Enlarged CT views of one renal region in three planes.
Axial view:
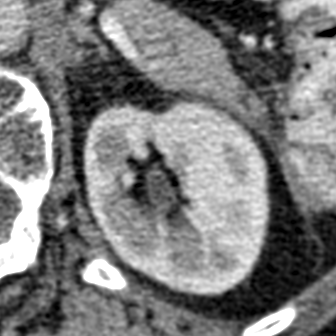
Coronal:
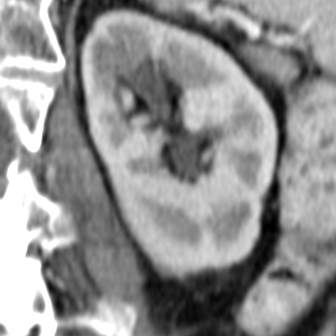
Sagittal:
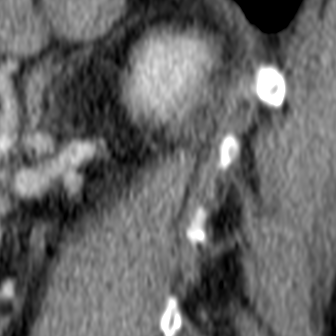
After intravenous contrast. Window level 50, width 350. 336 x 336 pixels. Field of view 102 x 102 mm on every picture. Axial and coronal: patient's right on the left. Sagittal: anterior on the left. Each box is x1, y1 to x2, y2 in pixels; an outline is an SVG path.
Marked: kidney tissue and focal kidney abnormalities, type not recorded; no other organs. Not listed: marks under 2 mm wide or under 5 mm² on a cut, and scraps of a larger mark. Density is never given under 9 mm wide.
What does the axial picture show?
The left renal parenchyma is at x1=79 y1=99 x2=271 y2=298.
No focal abnormality is marked in the left kidney on this image.
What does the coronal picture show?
Left kidney tissue: x1=77 y1=1 x2=282 y2=271.
No lesion is recorded in the left kidney on this cut.
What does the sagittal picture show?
The left renal parenchyma is at x1=124 y1=30 x2=218 y2=129.
No lesion is recorded in the left kidney on this cut.